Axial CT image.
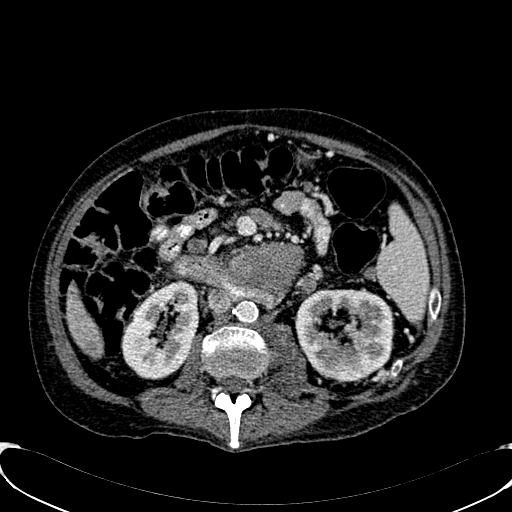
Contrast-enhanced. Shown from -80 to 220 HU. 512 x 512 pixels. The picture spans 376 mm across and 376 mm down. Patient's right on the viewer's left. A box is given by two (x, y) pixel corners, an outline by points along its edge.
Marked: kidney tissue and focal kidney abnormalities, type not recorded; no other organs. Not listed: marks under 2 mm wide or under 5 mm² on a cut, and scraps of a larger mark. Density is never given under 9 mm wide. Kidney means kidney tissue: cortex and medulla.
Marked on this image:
Right kidney tissue: outline (177, 282) (188, 284) (195, 290) (198, 300) (199, 323) (185, 359) (180, 366) (171, 373) (158, 379) (146, 379) (137, 374) (131, 367) (129, 367) (124, 360) (123, 338) (127, 331) (128, 324) (140, 308) (142, 303) (156, 292) (169, 287). Left kidney tissue: outline (326, 290) (355, 290) (374, 294) (374, 296) (383, 300) (391, 313) (392, 346) (389, 360) (365, 376) (359, 377) (357, 379) (340, 379) (323, 374) (314, 367) (304, 352) (297, 332) (298, 311) (300, 310) (307, 298) (319, 291).
No focal abnormality is marked in either kidney on this image.